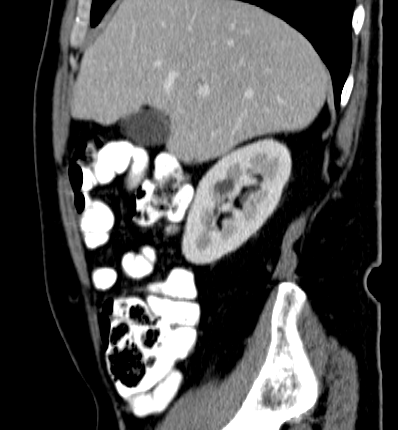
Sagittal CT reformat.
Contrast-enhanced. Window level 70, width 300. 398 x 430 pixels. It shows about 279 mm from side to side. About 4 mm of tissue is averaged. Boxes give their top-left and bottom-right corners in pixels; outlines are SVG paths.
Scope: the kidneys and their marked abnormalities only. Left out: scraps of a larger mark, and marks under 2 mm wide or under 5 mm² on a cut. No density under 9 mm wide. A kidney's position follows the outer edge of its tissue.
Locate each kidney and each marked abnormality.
Right kidney x1=181 y1=137 x2=292 y2=267.
[{"finding": "focal lesion", "kidney": "right", "site": "anterior interpolar region", "size": "15 by 10 mm", "density": "attenuation near 20 HU, close to water in density", "location": "x1=213 y1=177 x2=235 y2=196"}]